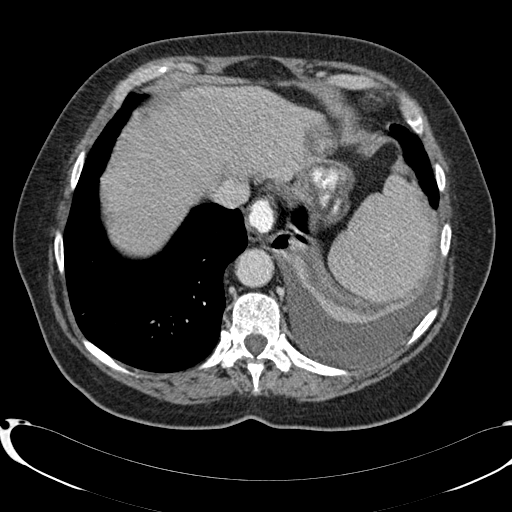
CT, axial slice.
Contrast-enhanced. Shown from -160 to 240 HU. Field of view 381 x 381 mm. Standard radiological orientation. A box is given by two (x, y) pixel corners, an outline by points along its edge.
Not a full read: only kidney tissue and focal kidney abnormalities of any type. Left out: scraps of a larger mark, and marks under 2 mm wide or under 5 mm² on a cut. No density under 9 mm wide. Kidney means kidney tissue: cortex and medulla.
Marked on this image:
This slice is about 4 cm above the level of the kidneys and shows no kidney.